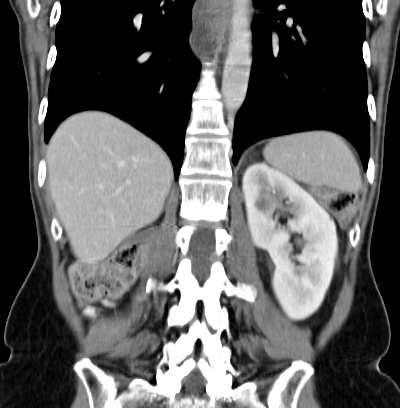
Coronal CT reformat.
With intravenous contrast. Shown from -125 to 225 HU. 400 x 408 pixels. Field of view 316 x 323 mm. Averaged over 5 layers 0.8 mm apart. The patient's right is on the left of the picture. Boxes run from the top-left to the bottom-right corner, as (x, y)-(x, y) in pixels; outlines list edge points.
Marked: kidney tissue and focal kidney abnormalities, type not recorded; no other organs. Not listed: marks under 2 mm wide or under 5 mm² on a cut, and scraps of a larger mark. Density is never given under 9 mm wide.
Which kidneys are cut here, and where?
There is no right kidney. Left kidney (241, 161)-(340, 321).
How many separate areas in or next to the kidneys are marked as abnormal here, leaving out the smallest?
One.
- 10 by 10 mm focal lesion of the left kidney, medial upper pole, at (255, 198)-(269, 211); mean about 40 HU, darker than the nearby kidney tissue (about 125 HU).